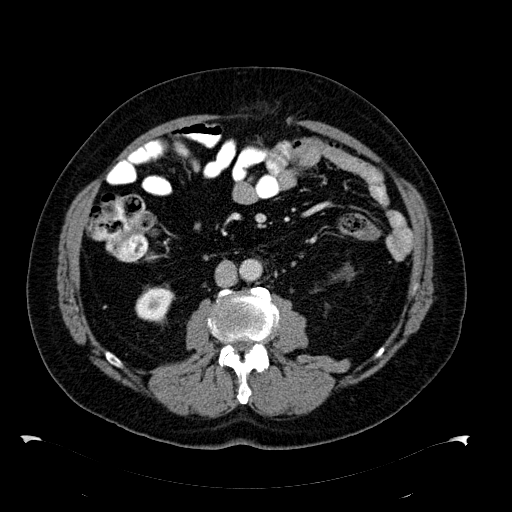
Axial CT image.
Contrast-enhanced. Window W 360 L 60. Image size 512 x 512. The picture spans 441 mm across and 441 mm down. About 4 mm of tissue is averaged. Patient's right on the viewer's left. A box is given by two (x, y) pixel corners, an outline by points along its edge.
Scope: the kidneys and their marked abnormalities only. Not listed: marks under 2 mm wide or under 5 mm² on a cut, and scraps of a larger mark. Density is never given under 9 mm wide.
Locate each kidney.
Right kidney tissue: outline (154, 288) (168, 289) (173, 294) (173, 300) (170, 307) (168, 308) (166, 315) (161, 322) (156, 322) (155, 320) (150, 320) (140, 317) (137, 311) (137, 303) (139, 298) (146, 291), cut through its lower pole. This cut lies at the very end of the left kidney.
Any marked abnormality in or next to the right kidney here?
No. No focal abnormality is marked in the right kidney on this image.
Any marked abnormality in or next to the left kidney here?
No.